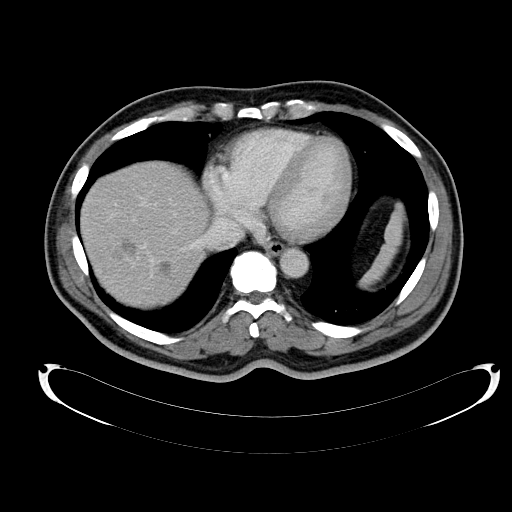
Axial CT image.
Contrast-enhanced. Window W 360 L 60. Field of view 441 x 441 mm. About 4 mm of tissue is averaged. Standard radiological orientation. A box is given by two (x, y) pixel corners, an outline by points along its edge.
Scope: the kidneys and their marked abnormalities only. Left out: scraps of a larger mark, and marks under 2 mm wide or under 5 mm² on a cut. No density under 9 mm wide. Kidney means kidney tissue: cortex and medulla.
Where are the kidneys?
The slice lies above the level of the kidneys, by roughly 6 cm; no kidney tissue is cut.
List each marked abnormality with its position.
None.